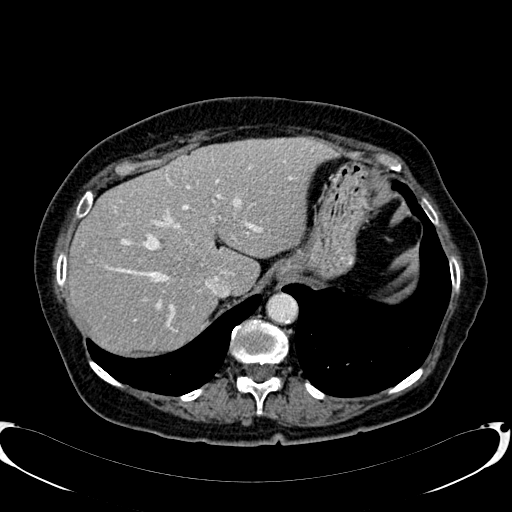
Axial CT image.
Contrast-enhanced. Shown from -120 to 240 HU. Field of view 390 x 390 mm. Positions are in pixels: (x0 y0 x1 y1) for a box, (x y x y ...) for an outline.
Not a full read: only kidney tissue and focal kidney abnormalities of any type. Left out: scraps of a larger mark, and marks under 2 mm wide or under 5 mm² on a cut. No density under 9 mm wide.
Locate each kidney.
This slice is less than 3 cm above the level of the kidney and shows no kidney.
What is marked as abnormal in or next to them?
None.